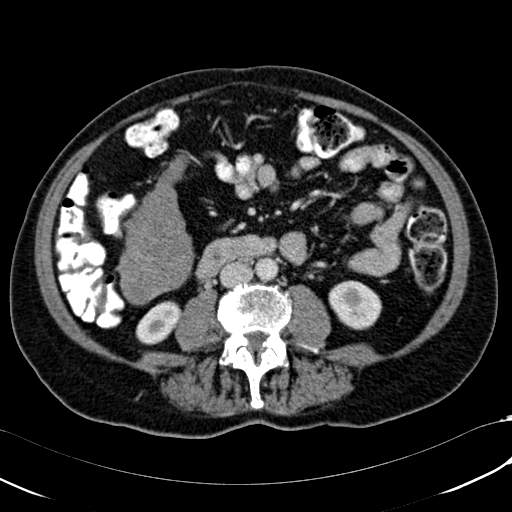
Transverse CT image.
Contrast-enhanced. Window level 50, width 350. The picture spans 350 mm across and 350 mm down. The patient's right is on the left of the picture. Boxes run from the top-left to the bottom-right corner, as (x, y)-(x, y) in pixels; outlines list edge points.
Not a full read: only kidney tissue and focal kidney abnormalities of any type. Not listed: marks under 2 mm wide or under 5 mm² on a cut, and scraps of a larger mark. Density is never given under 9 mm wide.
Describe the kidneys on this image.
Right kidney tissue: (134, 300)-(181, 346); the slice crosses its lower pole. Left kidney (328, 279)-(382, 330), at the level of its lower pole.
No lesion is recorded in either kidney on this cut.